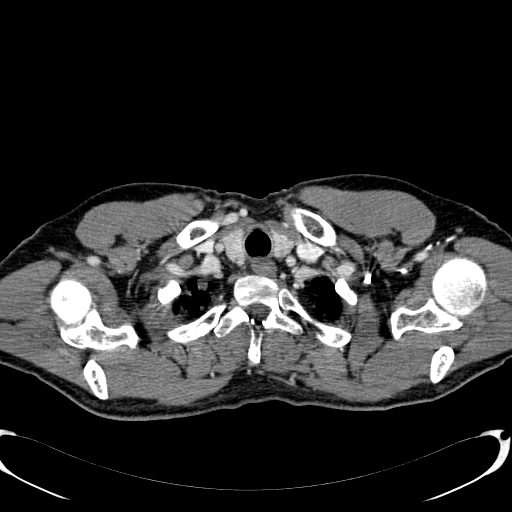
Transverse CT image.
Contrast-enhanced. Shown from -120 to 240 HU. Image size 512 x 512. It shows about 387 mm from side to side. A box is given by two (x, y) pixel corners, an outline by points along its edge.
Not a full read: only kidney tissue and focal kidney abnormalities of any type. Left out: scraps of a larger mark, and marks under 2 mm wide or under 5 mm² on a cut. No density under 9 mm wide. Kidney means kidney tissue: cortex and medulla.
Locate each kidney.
This slice is roughly 24 cm above the level of the kidney and shows no kidney.
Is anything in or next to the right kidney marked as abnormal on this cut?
No.
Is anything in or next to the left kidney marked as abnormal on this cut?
No.